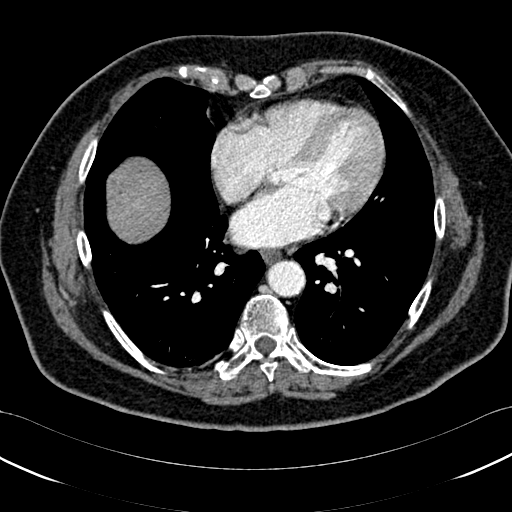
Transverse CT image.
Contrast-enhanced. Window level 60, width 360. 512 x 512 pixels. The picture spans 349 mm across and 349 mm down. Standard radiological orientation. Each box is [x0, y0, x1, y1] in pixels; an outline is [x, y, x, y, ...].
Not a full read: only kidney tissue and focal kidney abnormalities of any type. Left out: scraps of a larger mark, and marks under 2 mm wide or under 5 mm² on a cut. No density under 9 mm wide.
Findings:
This slice is about 7 cm above the level of the kidneys and shows no kidney.